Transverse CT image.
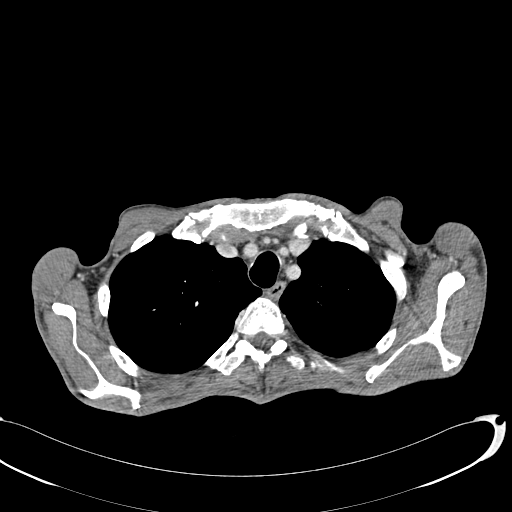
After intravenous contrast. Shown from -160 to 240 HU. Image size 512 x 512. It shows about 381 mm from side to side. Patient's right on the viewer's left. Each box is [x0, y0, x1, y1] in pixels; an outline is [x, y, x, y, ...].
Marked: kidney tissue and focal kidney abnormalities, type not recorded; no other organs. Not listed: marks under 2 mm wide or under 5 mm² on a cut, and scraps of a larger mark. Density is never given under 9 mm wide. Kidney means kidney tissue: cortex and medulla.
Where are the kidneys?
No kidney is on this slice, which lies roughly 28 cm above the level of the kidney.
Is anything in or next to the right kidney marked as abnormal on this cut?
No.
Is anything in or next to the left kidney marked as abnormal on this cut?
No.